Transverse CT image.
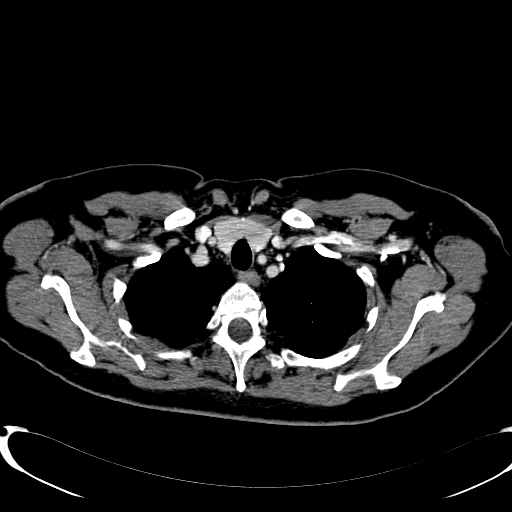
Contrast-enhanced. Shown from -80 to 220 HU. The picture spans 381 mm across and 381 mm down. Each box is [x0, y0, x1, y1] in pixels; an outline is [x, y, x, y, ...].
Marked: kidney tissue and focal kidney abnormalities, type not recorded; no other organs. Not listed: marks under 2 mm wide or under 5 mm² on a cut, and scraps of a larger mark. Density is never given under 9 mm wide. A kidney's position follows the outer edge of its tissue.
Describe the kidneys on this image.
The slice lies above the level of the kidneys, by roughly 23 cm; no kidney tissue is cut.